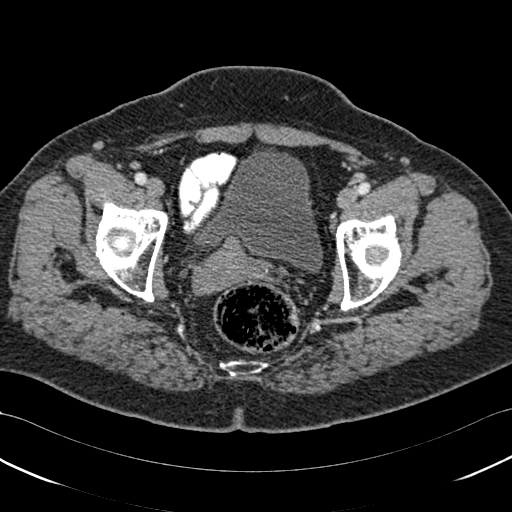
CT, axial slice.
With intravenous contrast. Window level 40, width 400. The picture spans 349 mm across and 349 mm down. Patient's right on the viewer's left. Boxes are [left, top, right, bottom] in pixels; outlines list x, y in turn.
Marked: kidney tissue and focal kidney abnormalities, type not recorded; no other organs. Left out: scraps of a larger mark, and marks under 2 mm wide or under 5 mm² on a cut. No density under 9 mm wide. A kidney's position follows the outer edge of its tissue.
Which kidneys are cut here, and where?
This slice is roughly 14 cm below the level of the kidneys and shows no kidney.
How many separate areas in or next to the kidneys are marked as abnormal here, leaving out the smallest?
None.